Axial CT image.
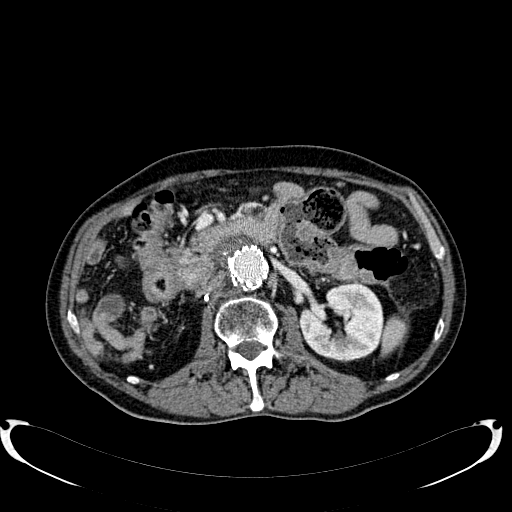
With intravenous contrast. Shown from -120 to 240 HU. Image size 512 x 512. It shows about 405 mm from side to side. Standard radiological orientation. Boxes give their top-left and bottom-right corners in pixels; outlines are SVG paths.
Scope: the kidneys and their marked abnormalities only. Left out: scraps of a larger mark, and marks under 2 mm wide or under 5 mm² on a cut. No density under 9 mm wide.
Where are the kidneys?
There is no right kidney. Left kidney x1=298 y1=281 x2=385 y2=362, at the level of its interpolar region.
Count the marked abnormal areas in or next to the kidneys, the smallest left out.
None to list on this cut.